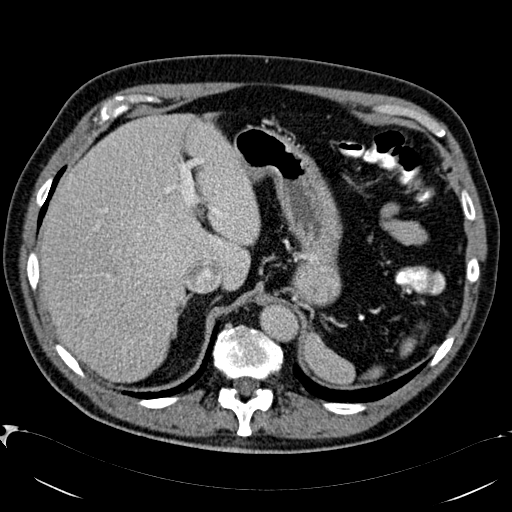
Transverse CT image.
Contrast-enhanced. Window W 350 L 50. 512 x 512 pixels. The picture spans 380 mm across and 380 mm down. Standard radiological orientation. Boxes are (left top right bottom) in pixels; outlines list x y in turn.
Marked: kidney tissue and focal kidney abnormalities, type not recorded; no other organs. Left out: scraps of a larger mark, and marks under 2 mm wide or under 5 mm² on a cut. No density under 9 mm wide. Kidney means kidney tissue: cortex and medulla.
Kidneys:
This slice is less than 3 cm above the level of the kidney and shows no kidney.